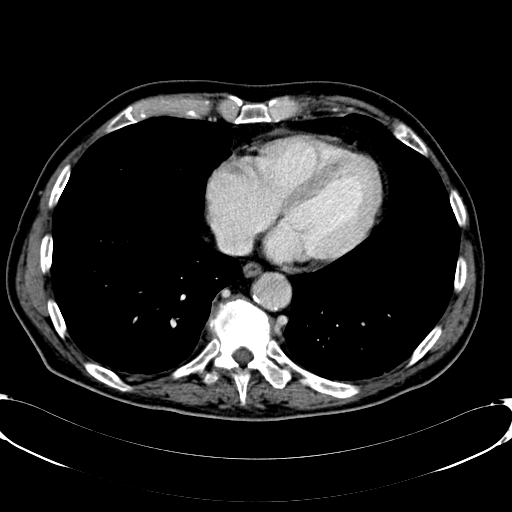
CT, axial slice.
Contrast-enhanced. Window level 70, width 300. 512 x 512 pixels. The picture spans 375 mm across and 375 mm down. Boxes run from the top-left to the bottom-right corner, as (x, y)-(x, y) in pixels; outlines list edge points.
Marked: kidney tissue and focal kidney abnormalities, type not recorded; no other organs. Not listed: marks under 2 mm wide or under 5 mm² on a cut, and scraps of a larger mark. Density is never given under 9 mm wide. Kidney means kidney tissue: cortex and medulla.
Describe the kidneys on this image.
The slice lies above the level of the kidneys, by roughly 8 cm; no kidney tissue is cut.